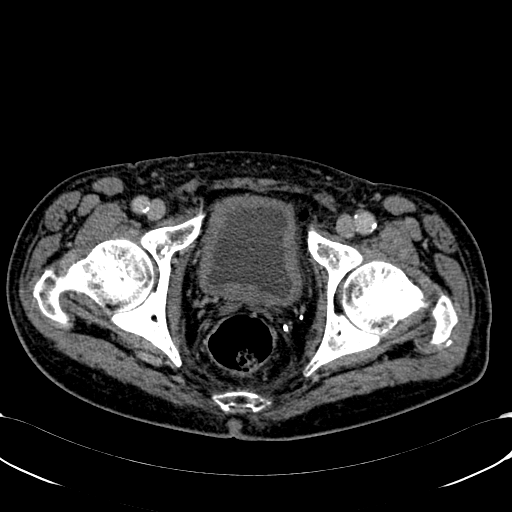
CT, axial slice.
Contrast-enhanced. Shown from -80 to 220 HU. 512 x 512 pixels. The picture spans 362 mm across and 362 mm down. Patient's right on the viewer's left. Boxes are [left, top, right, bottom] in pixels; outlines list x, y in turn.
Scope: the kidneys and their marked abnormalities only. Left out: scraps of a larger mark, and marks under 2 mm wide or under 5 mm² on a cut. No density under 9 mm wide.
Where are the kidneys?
No kidney is on this slice, which lies roughly 16 cm below the level of the kidneys.
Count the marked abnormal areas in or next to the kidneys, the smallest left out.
None.